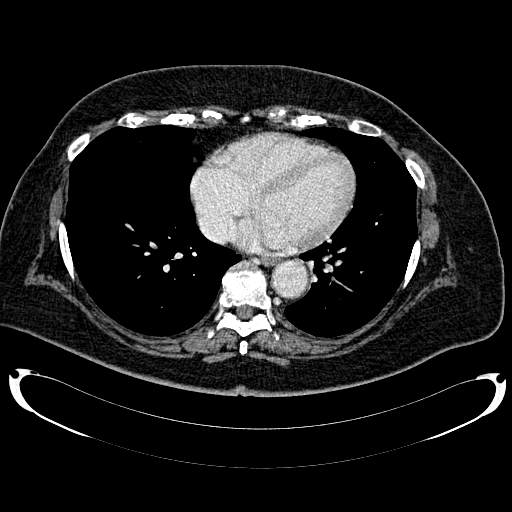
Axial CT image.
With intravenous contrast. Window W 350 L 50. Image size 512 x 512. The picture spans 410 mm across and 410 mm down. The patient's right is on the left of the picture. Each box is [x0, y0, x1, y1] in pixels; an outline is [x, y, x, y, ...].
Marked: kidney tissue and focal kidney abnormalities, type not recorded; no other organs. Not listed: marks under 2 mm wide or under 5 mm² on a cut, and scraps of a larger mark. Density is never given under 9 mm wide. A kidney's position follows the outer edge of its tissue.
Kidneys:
No kidney is on this slice, which lies about 14 cm above the level of the kidney.